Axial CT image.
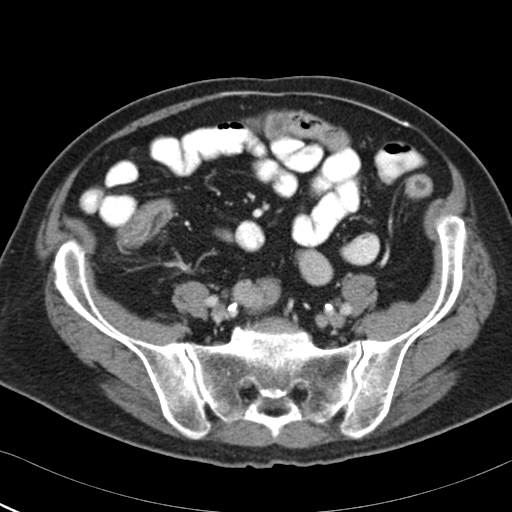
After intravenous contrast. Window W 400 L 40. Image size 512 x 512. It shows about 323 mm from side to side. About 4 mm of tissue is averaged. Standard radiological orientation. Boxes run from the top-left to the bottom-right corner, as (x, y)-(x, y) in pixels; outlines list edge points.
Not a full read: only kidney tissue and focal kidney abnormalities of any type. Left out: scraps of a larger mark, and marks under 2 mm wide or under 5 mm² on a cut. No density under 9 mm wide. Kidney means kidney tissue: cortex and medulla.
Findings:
The slice lies below the level of the kidneys, by roughly 7 cm; no kidney tissue is cut.